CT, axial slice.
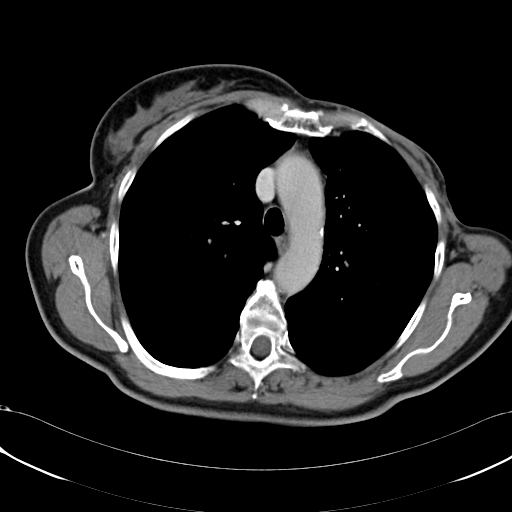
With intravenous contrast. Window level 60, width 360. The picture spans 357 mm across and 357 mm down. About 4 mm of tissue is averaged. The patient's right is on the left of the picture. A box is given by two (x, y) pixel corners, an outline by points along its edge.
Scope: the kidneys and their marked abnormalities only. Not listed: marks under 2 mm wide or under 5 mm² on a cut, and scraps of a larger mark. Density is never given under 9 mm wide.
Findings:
No kidney is on this slice, which lies roughly 21 cm above the level of the kidneys.